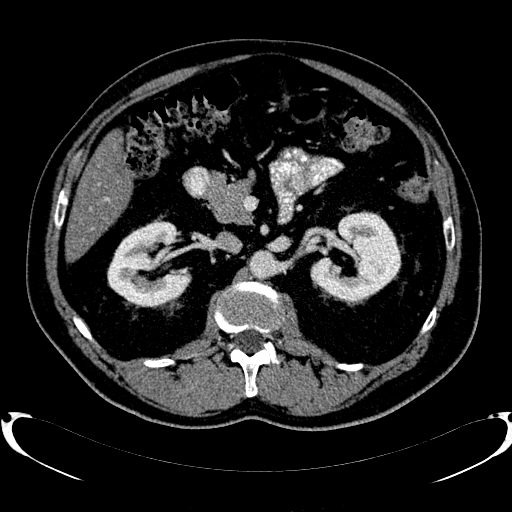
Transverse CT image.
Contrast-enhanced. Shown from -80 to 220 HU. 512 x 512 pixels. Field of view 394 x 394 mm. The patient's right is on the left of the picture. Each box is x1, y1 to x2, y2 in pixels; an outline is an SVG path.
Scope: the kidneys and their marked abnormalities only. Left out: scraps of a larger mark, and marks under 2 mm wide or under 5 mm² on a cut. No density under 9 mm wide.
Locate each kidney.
Right kidney x1=105 y1=220 x2=194 y2=310, at the level of its interpolar region. Left kidney x1=309 y1=210 x2=402 y2=304; the slice crosses its interpolar region.
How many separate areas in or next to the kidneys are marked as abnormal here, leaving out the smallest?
None.
No abnormality is recorded in either kidney on this cut.